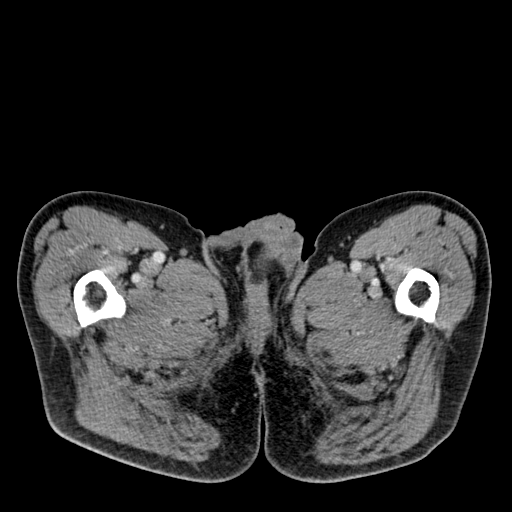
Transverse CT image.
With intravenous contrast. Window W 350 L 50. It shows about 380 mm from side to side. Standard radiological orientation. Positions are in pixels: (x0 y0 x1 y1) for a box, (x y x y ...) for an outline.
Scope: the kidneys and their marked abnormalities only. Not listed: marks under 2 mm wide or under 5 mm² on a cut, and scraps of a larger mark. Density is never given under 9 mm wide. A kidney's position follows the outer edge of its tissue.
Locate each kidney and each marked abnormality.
This slice is roughly 24 cm below the level of the kidney and shows no kidney.